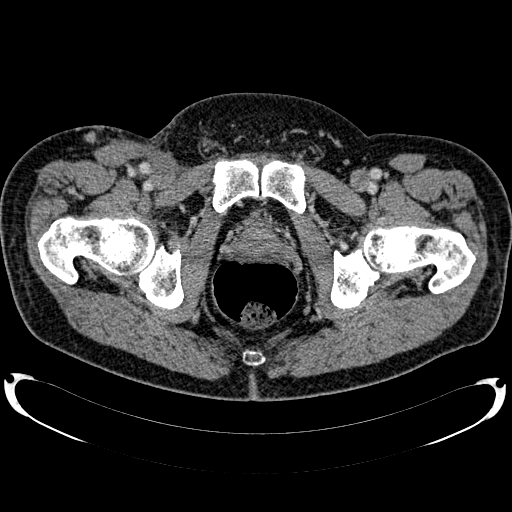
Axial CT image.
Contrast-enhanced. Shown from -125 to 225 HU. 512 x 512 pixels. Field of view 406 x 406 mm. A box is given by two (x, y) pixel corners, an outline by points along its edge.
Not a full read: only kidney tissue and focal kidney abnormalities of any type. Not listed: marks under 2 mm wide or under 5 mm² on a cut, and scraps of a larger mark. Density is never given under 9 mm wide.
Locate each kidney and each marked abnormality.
No kidney is on this slice, which lies roughly 20 cm below the level of the kidneys.